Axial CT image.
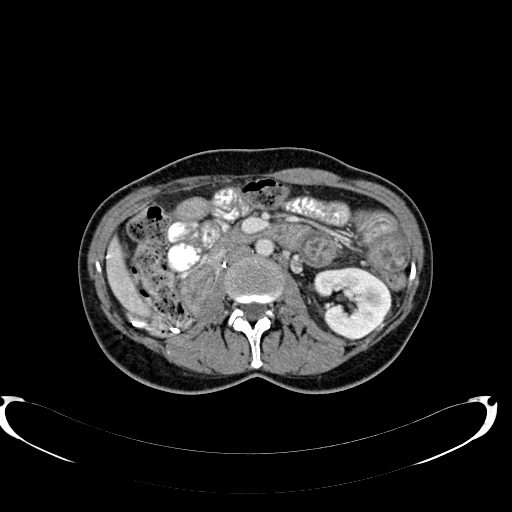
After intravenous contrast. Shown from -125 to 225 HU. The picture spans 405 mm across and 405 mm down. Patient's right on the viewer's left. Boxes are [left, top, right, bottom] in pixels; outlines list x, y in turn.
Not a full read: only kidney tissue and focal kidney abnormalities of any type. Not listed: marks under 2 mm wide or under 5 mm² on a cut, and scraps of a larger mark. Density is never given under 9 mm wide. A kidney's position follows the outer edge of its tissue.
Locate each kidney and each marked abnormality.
There is no right kidney. Left kidney [313, 266, 393, 341], cut through its middle third.
No focal abnormality is recorded in the left kidney on this cut.